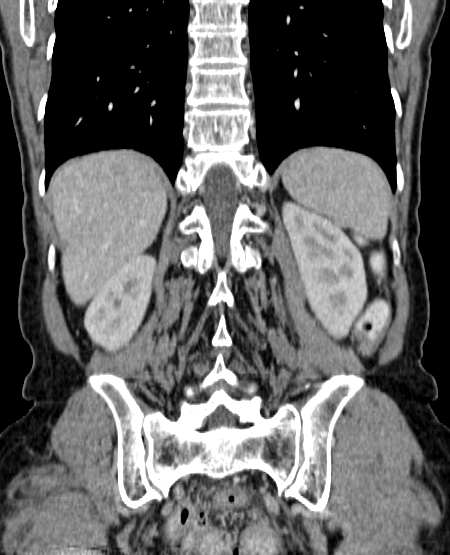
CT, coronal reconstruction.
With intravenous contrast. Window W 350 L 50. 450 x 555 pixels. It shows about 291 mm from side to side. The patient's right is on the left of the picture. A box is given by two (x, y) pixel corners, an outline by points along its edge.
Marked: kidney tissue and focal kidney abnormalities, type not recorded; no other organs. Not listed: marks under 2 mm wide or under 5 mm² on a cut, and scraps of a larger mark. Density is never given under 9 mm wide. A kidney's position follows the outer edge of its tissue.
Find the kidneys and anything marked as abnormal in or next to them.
Right kidney (83, 251)-(156, 350). Left kidney (282, 202)-(368, 341).
No focal abnormality is recorded in either kidney on this cut.